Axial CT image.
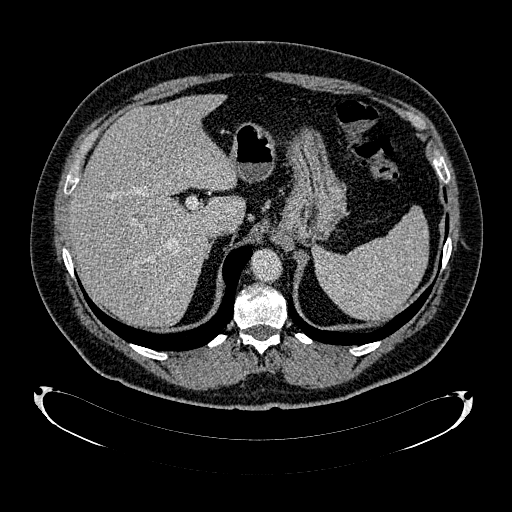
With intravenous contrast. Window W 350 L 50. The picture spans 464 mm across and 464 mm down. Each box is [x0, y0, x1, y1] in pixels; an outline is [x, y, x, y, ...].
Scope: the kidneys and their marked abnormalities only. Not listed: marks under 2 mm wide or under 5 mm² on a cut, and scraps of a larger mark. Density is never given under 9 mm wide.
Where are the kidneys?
This slice is less than 3 cm above the level of the kidneys and shows no kidney.
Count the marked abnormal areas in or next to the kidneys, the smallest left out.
None.